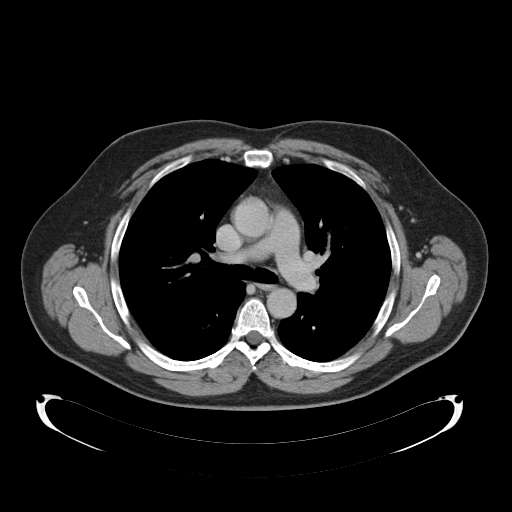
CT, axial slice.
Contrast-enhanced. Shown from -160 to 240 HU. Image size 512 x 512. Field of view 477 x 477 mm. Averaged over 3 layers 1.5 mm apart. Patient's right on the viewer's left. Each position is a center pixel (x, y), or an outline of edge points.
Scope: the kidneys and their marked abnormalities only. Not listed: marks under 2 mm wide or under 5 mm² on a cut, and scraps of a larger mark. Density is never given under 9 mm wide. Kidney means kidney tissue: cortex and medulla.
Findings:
No kidney is on this slice, which lies roughly 17 cm above the level of the kidneys.